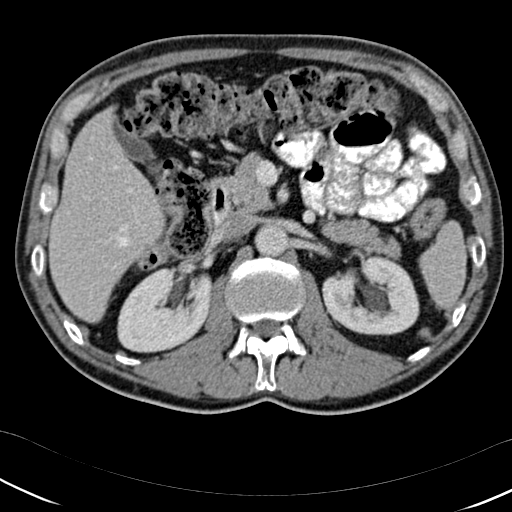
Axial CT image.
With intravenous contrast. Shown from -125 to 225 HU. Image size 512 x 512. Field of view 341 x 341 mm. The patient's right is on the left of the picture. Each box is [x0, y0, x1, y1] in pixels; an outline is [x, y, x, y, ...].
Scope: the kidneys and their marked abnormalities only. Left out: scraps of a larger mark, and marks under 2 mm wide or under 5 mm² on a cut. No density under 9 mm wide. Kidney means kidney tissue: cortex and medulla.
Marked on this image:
Right kidney tissue: [116, 267, 212, 355], cut through its interpolar region. The left renal parenchyma is at [321, 256, 420, 337], at the level of its interpolar region.
No focal abnormality is recorded in either kidney on this cut.